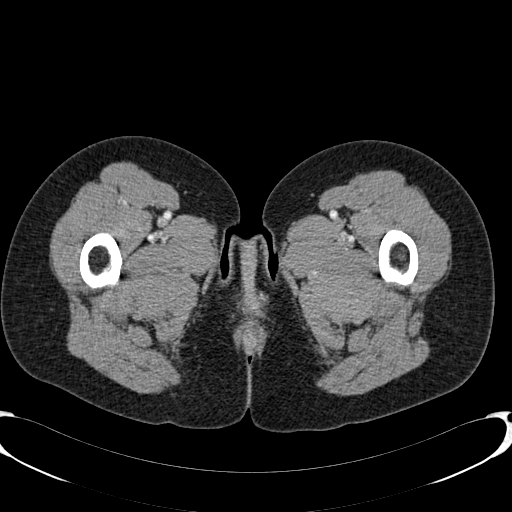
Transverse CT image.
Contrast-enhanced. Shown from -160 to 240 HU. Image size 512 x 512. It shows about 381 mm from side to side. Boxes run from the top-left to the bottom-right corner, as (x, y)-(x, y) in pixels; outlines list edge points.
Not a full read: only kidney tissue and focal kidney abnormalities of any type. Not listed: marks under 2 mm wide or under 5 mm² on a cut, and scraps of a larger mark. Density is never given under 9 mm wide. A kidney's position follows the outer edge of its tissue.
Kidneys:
The slice lies below the level of the kidneys, by roughly 26 cm; no kidney tissue is cut.